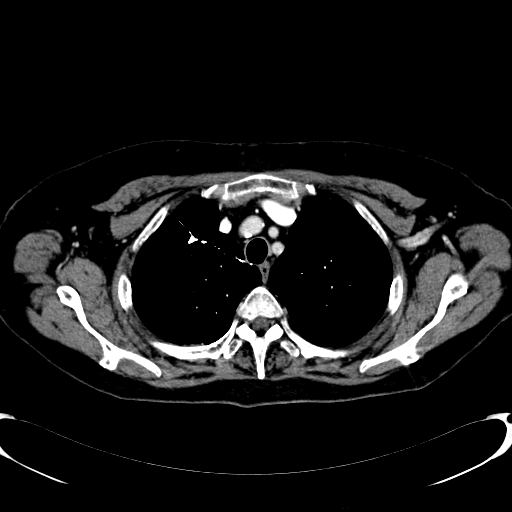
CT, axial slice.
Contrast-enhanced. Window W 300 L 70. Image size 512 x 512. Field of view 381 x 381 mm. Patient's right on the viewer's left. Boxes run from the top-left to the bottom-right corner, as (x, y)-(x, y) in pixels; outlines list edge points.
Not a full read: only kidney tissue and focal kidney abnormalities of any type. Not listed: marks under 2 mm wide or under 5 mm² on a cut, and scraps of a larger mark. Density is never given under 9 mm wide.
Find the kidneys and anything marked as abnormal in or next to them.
This slice is roughly 22 cm above the level of the kidney and shows no kidney.